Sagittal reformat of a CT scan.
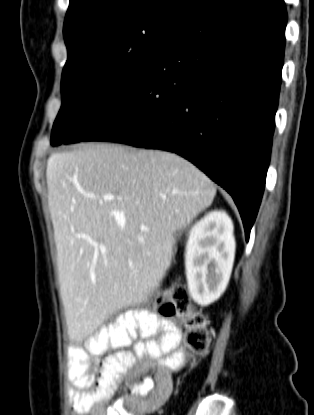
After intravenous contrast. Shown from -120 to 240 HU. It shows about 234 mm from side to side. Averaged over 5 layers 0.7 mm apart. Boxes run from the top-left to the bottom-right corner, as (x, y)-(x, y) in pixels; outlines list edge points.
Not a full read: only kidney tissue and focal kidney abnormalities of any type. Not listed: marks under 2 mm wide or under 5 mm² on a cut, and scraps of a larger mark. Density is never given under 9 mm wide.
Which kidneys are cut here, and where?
Right kidney (184, 209)-(237, 308).
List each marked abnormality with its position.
The right kidney shows no marked focal lesion here.